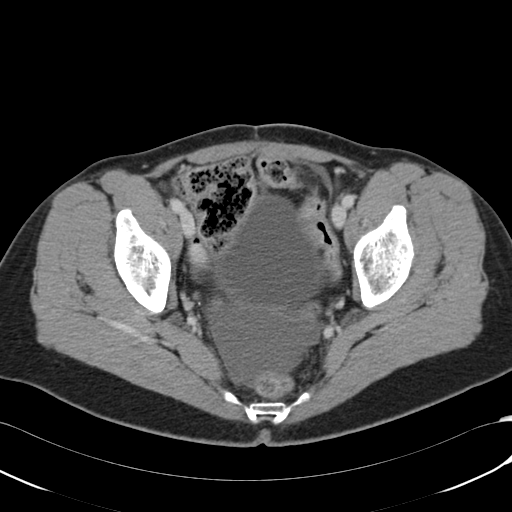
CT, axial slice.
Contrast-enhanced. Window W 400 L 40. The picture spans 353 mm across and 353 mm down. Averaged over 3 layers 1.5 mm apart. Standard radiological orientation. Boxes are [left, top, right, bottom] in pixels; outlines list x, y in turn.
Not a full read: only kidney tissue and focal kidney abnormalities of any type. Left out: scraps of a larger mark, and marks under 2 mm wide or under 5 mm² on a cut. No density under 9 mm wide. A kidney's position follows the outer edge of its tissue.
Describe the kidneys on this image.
The slice lies below the level of the kidneys, by about 13 cm; no kidney tissue is cut.